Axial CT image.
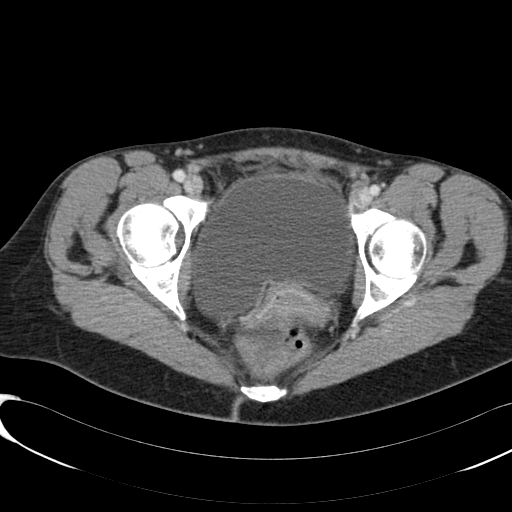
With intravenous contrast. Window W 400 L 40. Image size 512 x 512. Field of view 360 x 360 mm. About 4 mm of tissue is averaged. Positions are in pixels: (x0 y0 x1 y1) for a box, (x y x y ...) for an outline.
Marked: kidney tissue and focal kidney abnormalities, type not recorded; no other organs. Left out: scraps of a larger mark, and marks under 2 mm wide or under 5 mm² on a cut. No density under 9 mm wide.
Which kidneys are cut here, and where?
No kidney is on this slice, which lies roughly 15 cm below the level of the kidneys.
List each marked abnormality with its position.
None.